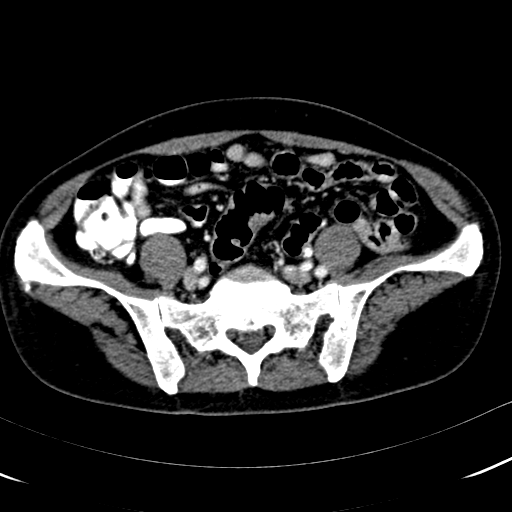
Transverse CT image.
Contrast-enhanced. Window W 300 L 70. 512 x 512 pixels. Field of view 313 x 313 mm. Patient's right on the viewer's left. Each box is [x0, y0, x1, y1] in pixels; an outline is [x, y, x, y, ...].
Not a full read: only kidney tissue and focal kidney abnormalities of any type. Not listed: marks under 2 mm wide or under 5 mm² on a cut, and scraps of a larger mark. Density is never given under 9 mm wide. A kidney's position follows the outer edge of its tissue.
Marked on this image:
No kidney is on this slice, which lies about 8 cm below the level of the kidneys.